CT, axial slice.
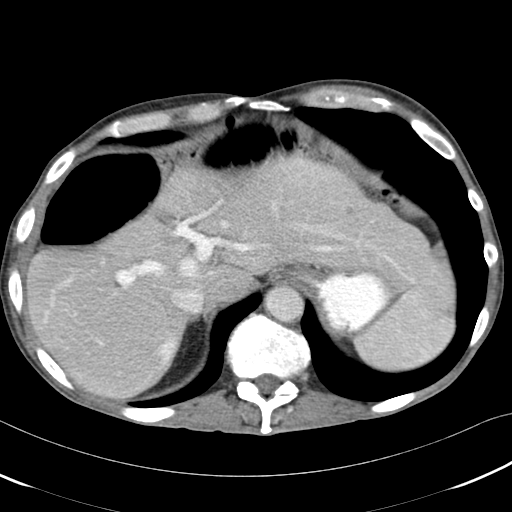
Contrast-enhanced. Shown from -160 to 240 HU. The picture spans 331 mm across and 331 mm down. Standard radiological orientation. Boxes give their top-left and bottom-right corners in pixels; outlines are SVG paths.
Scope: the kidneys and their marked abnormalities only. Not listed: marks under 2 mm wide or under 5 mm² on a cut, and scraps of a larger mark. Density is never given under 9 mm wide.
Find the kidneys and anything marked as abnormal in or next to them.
The slice lies above the level of the kidneys, by less than 3 cm; no kidney tissue is cut.